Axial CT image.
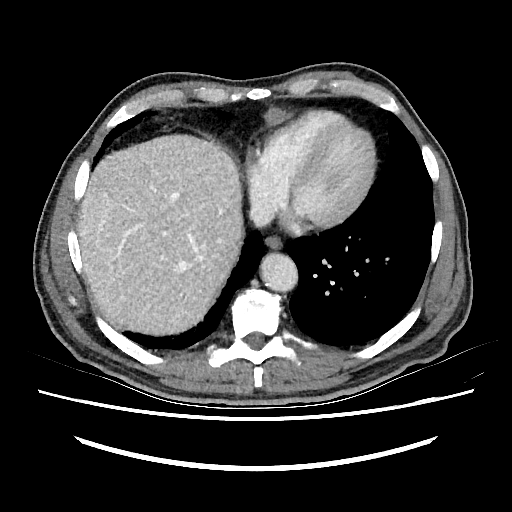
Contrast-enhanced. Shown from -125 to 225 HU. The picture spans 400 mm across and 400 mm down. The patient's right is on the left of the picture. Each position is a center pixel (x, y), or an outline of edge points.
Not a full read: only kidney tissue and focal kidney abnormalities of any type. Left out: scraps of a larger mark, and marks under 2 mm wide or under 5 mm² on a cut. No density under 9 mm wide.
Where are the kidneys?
The slice lies above the level of the kidneys, by about 6 cm; no kidney tissue is cut.
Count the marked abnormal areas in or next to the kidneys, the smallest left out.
None.